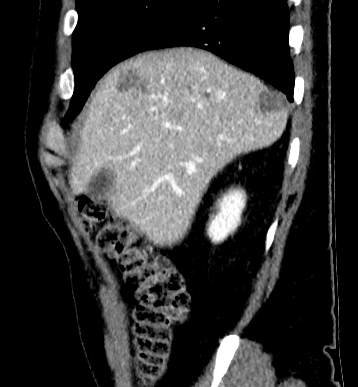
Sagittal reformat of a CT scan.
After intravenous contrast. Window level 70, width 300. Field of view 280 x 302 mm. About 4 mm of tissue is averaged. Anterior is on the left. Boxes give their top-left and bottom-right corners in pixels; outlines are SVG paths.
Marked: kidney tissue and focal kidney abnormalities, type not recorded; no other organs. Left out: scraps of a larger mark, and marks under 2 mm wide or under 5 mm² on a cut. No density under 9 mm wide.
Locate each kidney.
The right renal parenchyma is at x1=206 y1=187 x2=247 y2=244.
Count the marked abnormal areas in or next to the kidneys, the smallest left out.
None.
No focal abnormality is marked in the right kidney on this image.